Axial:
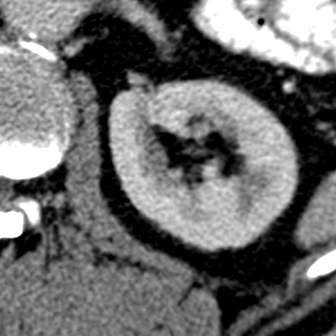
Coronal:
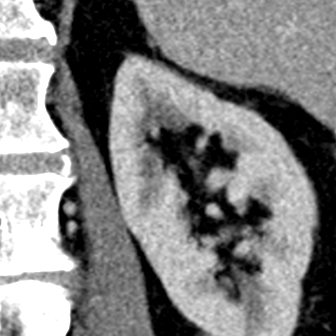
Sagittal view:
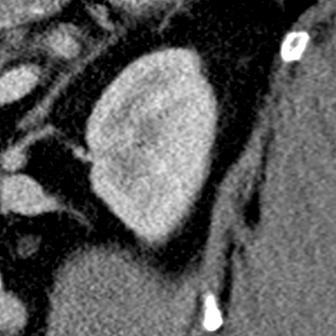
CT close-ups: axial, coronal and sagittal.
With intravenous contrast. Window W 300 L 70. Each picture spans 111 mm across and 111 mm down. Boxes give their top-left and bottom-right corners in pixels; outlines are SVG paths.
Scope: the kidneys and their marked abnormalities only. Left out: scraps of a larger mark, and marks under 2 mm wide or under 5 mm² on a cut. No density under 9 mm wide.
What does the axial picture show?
Left kidney tissue: x1=106 y1=76 x2=301 y2=254.
No focal abnormality is recorded in the left kidney on this cut.
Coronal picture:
Left kidney tissue: x1=106 y1=50 x2=323 y2=335.
The left kidney shows no marked focal abnormality here.
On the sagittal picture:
The left renal parenchyma is at x1=83 y1=45 x2=220 y2=247.
No focal abnormality is marked in the left kidney on this image.